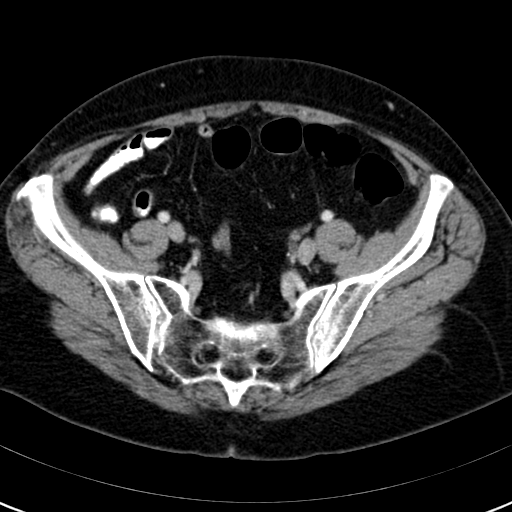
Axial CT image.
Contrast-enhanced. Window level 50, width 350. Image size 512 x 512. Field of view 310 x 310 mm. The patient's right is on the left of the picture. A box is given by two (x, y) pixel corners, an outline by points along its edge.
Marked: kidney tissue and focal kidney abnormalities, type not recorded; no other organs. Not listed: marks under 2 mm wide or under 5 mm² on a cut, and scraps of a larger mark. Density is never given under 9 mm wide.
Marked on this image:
The slice lies below the level of the kidneys, by about 12 cm; no kidney tissue is cut.